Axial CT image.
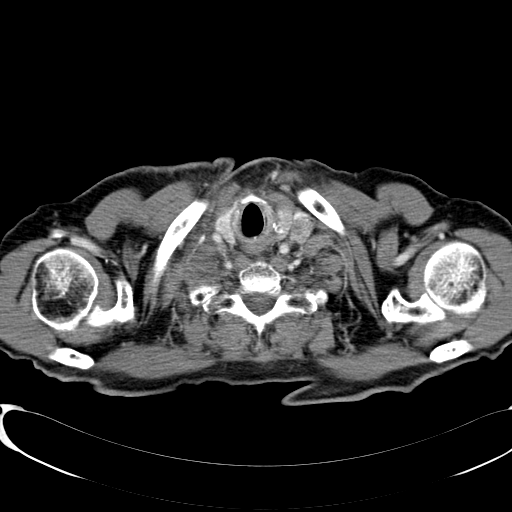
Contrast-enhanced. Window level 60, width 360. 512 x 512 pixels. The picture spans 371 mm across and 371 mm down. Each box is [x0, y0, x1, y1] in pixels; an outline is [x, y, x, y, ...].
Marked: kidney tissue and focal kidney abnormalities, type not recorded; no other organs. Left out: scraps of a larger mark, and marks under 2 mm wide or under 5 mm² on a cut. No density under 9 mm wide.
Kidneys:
The slice lies above the level of the kidneys, by roughly 25 cm; no kidney tissue is cut.